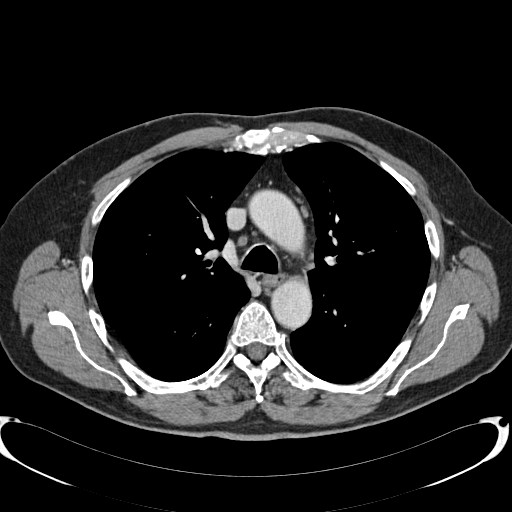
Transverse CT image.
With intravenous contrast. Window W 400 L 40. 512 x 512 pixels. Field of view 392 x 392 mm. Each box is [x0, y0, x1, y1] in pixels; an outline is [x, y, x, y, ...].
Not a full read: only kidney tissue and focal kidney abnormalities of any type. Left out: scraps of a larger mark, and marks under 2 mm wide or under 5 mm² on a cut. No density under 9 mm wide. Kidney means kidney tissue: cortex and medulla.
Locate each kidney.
The slice lies above the level of the kidneys, by roughly 18 cm; no kidney tissue is cut.
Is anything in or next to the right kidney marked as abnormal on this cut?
No.
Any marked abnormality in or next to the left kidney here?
No.